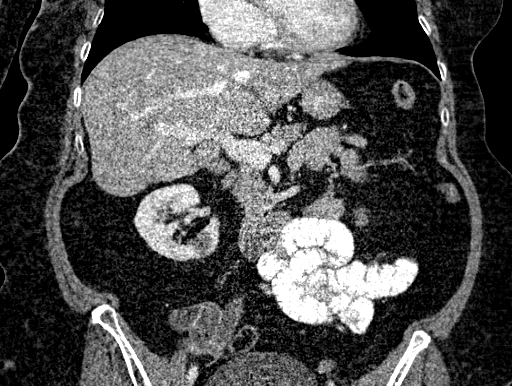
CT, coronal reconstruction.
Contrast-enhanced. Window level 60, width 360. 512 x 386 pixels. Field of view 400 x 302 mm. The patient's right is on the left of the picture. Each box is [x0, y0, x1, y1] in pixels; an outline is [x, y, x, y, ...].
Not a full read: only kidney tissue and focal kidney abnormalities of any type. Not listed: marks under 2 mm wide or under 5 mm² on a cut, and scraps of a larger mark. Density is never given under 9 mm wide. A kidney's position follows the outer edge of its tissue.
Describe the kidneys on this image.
Right kidney [134, 182, 223, 263]. On the left, this cut meets only the lesion; it joins the kidney tissue on other slices.
Right renal lesion, at [196, 237, 213, 251]; only its edge is cut here. Left renal lesion, at [356, 219, 363, 225]; under 5 mm on this cut.
Summary: two marked lesions.